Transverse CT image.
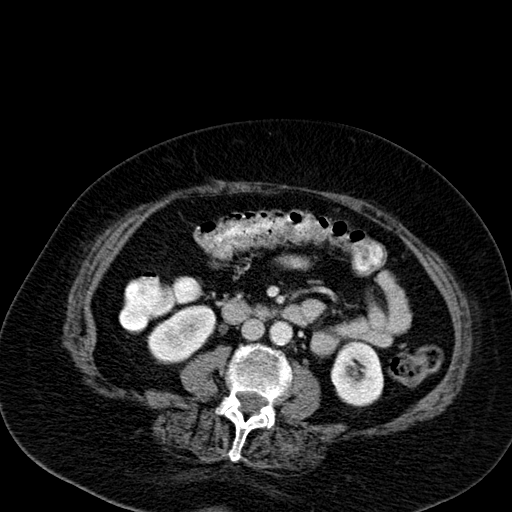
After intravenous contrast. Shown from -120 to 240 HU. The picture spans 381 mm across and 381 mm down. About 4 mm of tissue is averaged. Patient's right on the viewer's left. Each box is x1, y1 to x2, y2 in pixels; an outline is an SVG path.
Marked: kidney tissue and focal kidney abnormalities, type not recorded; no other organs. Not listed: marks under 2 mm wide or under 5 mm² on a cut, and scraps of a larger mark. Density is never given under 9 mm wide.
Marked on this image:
The right renal parenchyma is at x1=147 y1=304 x2=218 y2=363; the slice crosses its lower pole. Left kidney x1=330 y1=341 x2=386 y2=408; the slice crosses its lower pole.
No focal abnormality is marked in either kidney on this image.